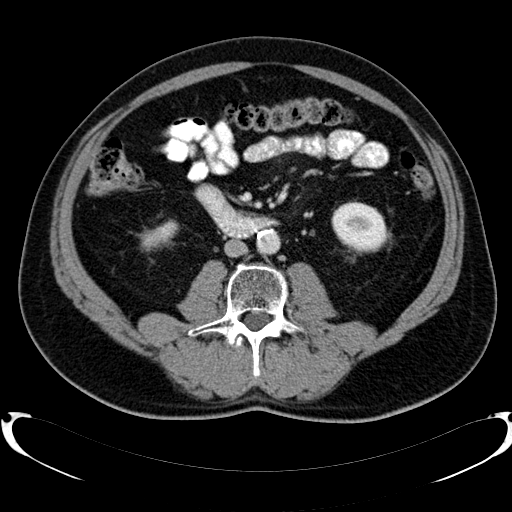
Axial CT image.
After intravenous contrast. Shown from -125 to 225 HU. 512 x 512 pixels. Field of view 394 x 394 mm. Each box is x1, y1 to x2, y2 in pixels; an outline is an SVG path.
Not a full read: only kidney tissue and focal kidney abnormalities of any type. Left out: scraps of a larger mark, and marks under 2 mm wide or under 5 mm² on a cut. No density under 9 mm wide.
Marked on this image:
Right kidney tissue: outline M167 222H174L176 224V230L172 238L168 241H162L161 240L150 250L145 249L143 247V241L151 233L154 232Z; the slice crosses its lower pole. Left kidney tissue: outline M350 203H358L369 206L380 213L383 217V224L386 231V240L380 248L372 250H359L350 248L338 236L333 225L334 215L343 205Z; the slice crosses its lower pole.
No focal abnormality is marked in either kidney on this image.